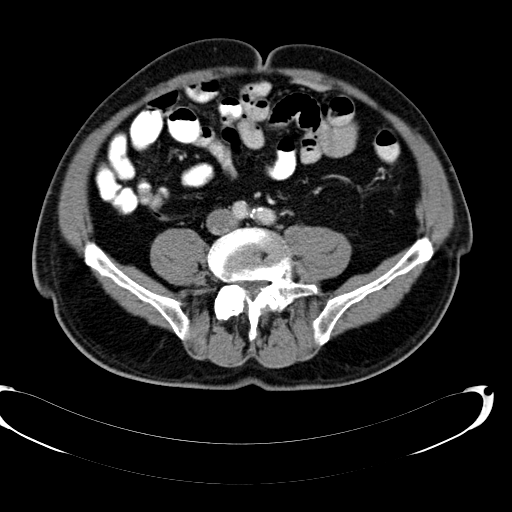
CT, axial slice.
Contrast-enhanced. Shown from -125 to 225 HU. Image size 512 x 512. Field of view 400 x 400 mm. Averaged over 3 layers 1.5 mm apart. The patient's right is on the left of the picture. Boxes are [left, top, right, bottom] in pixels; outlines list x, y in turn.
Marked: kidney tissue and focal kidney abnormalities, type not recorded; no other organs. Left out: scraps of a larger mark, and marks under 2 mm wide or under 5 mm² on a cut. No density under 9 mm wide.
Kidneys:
This slice is about 4 cm below the level of the kidney and shows no kidney.